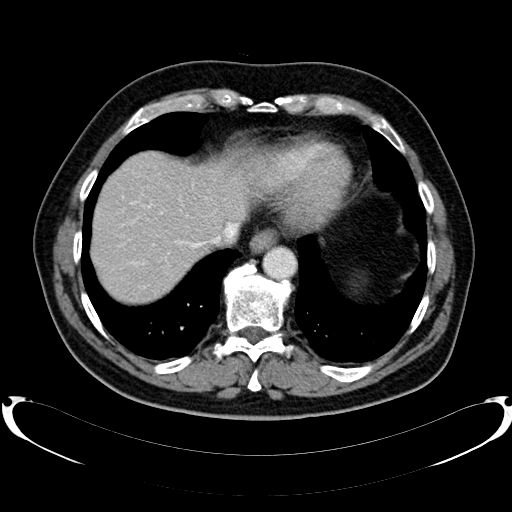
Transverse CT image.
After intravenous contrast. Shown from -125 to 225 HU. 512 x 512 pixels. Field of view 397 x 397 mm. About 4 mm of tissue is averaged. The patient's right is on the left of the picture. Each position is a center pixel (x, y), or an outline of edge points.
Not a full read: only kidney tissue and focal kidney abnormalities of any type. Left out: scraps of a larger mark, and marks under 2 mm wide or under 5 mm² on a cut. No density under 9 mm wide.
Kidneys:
This slice is roughly 7 cm above the level of the kidneys and shows no kidney.